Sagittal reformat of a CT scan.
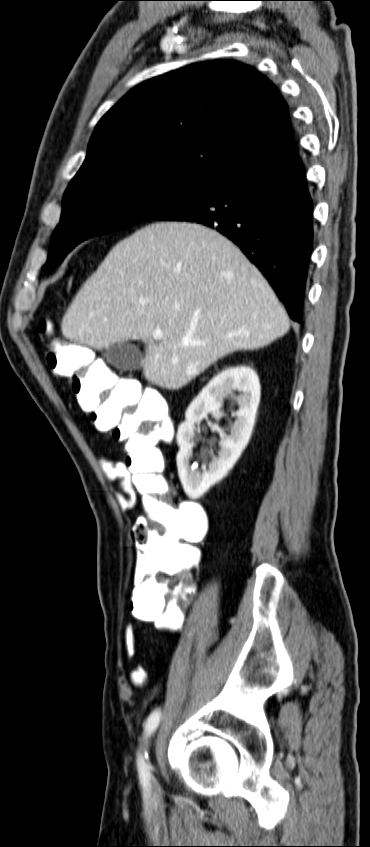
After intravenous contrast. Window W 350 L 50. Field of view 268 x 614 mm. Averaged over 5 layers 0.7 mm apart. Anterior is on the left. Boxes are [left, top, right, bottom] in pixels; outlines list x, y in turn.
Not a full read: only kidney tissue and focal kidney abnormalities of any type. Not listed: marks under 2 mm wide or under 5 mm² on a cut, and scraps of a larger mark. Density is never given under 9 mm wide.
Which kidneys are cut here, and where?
The right renal parenchyma is at [175, 364, 263, 501].
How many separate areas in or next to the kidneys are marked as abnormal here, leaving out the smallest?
None.
The right kidney shows no marked lesion here.